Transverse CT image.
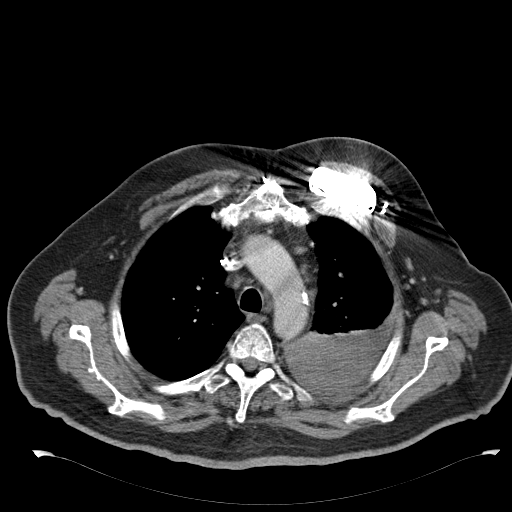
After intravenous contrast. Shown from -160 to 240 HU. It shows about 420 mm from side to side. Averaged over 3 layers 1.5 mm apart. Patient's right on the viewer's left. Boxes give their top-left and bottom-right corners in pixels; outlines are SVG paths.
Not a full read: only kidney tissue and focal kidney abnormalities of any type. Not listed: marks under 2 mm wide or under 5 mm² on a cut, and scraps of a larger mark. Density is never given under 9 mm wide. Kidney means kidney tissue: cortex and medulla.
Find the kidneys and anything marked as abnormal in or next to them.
The slice lies above the level of the kidneys, by roughly 21 cm; no kidney tissue is cut.